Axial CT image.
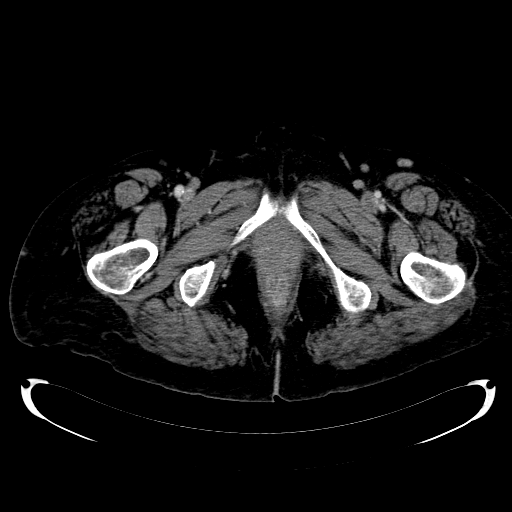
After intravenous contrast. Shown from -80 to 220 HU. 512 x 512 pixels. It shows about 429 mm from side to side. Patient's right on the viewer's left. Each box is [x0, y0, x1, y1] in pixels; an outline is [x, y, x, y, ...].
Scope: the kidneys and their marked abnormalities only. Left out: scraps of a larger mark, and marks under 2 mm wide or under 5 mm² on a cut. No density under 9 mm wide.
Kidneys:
This slice is about 21 cm below the level of the kidney and shows no kidney.